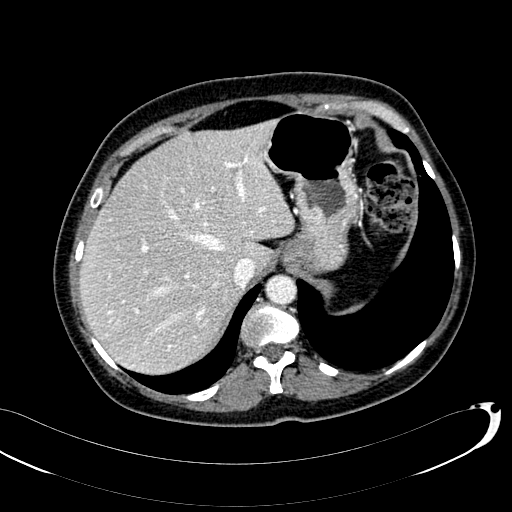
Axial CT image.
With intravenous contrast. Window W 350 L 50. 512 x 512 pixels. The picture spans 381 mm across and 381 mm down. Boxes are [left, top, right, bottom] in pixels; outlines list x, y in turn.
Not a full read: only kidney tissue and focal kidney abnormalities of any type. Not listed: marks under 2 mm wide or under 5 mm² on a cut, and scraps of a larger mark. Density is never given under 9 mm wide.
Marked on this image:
This slice is roughly 4 cm above the level of the kidneys and shows no kidney.